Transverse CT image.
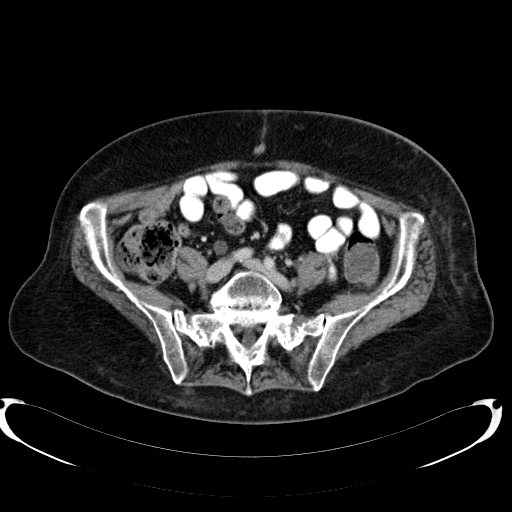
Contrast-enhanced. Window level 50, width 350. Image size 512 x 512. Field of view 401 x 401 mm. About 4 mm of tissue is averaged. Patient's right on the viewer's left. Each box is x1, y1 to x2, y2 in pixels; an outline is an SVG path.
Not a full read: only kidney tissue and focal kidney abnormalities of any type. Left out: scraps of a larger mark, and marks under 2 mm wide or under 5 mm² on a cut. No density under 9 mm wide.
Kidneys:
The slice lies below the level of the kidneys, by roughly 4 cm; no kidney tissue is cut.